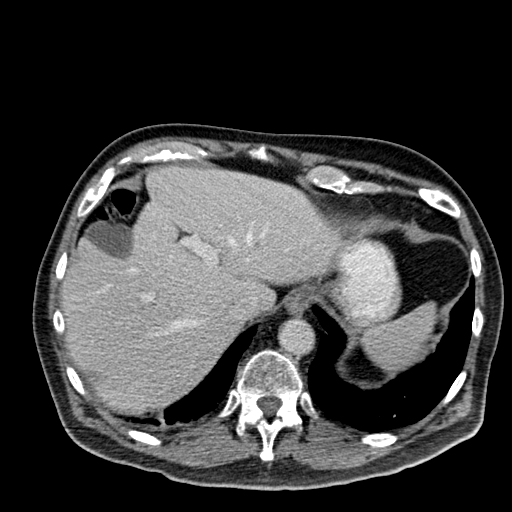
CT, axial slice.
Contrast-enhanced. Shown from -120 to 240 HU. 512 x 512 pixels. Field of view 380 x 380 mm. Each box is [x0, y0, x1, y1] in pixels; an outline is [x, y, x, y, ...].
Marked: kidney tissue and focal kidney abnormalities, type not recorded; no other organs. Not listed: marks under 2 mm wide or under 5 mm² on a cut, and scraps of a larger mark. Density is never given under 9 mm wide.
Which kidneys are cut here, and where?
No kidney is on this slice, which lies about 4 cm above the level of the kidney.
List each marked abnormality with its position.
None.